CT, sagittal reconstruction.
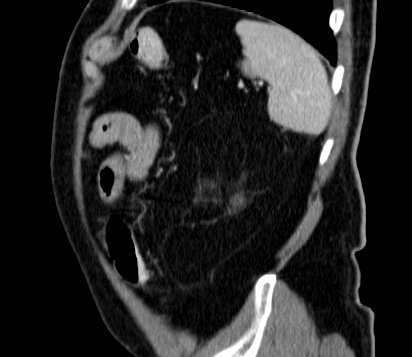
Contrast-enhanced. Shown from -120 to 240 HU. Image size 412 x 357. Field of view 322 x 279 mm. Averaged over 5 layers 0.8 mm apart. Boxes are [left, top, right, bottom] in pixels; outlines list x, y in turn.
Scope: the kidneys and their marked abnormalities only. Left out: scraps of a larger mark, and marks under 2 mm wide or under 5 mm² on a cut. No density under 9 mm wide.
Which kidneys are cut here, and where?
No left kidney tissue is outlined on this cut, only the focal lesion.
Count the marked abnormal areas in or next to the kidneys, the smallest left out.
One.
14 by 12 mm focal lesion of the left kidney, at [230, 191, 248, 210].